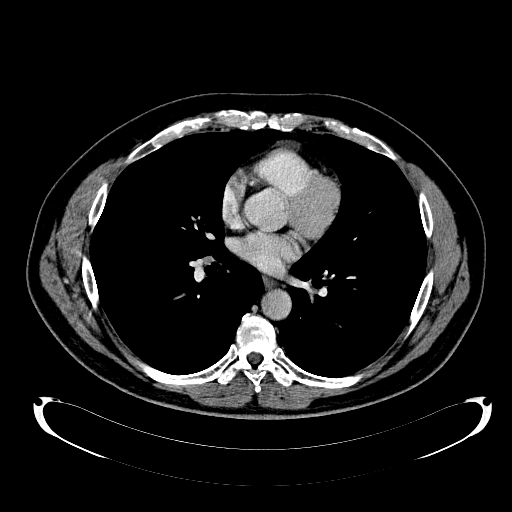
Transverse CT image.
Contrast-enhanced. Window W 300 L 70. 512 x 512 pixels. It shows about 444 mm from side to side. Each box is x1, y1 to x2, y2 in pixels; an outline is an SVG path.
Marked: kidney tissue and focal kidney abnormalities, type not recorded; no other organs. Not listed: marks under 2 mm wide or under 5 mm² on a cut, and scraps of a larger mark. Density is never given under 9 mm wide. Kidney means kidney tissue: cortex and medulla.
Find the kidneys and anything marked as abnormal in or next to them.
The slice lies above the level of the kidneys, by roughly 14 cm; no kidney tissue is cut.